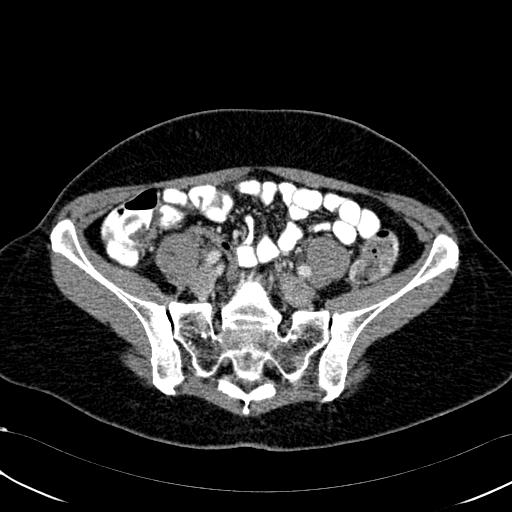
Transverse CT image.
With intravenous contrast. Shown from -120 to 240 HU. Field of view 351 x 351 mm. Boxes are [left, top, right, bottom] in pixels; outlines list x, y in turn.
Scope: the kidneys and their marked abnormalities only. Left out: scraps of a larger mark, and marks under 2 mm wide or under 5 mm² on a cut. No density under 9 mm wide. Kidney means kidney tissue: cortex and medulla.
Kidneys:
This slice is roughly 7 cm below the level of the kidneys and shows no kidney.